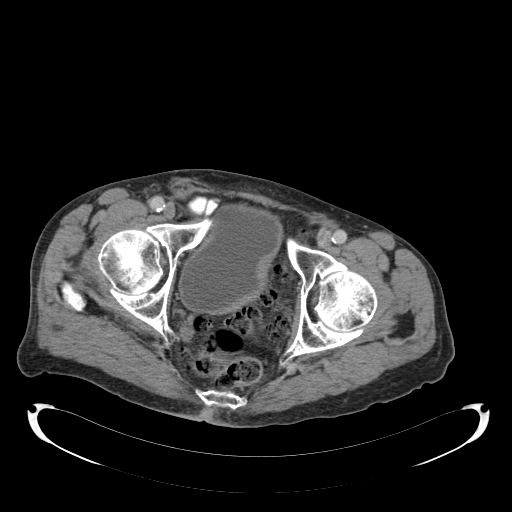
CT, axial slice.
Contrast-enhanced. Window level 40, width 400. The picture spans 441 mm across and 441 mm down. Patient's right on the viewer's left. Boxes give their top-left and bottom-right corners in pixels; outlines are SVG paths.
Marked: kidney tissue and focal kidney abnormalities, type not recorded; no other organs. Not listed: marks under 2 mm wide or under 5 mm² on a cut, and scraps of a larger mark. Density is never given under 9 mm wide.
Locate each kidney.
No kidney is on this slice, which lies about 12 cm below the level of the kidneys.
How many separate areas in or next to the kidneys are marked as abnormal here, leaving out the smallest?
None.